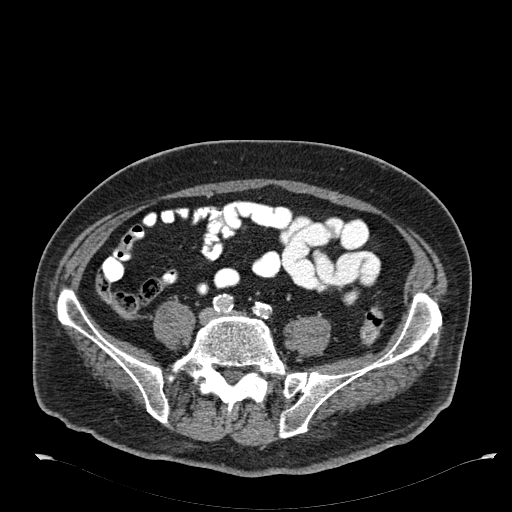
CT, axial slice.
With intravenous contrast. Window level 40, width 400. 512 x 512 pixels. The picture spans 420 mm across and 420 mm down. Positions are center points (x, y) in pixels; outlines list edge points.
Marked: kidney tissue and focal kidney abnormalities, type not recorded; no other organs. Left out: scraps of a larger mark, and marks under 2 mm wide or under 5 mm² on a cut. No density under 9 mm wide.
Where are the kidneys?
No kidney is on this slice, which lies roughly 7 cm below the level of the kidneys.
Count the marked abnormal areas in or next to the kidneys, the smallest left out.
None.